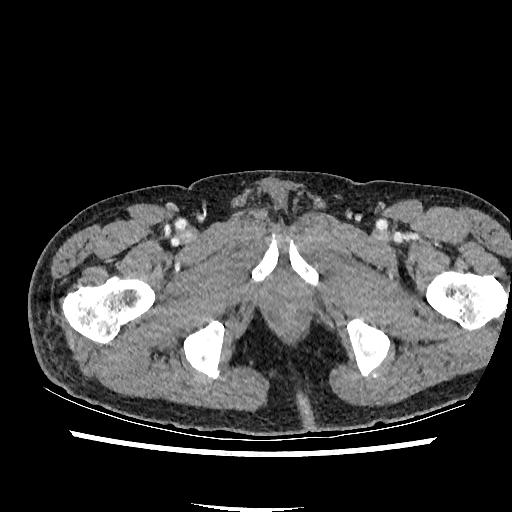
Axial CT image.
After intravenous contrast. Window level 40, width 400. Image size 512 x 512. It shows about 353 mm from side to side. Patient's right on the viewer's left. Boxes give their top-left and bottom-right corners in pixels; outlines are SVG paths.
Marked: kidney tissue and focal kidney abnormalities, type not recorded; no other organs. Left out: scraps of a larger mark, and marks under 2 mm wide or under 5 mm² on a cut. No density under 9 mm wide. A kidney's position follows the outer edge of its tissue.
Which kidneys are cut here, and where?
The slice lies below the level of the kidneys, by roughly 22 cm; no kidney tissue is cut.
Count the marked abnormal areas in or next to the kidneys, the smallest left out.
None.